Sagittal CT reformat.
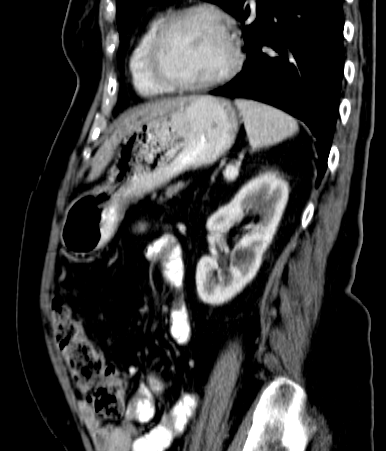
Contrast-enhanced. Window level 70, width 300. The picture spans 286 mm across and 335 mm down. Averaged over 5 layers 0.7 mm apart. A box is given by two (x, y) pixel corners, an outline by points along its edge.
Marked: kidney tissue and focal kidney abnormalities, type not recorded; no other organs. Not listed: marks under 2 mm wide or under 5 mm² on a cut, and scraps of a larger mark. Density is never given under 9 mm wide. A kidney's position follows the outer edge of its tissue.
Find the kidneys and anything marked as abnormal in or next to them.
Left kidney tissue: outline (270, 170) (277, 172) (287, 181) (289, 186) (289, 193) (287, 204) (279, 222) (278, 228) (268, 248) (265, 251) (260, 267) (255, 277) (229, 301) (218, 305) (209, 305) (204, 303) (198, 297) (195, 281) (198, 261) (201, 257) (205, 255) (216, 255) (219, 266) (222, 269) (225, 270) (228, 268) (231, 262) (234, 264) (239, 265) (244, 262) (243, 259) (245, 257) (252, 257) (254, 254) (246, 250) (235, 253) (233, 259) (230, 253) (234, 245) (239, 241) (244, 234) (246, 227) (250, 224) (255, 224) (260, 219) (260, 215) (257, 212) (246, 212) (238, 223) (235, 224) (225, 233) (223, 233) (222, 235) (216, 235) (209, 232) (206, 228) (206, 223) (209, 217) (218, 208) (227, 204) (249, 180) (261, 172).
1.7 x 1.0 cm abnormality of the left kidney, mid portion, at (232, 249)-(255, 266); average density 15 HU, close to water in density.